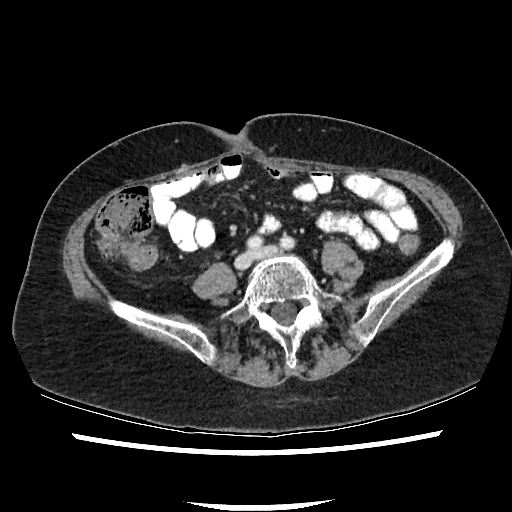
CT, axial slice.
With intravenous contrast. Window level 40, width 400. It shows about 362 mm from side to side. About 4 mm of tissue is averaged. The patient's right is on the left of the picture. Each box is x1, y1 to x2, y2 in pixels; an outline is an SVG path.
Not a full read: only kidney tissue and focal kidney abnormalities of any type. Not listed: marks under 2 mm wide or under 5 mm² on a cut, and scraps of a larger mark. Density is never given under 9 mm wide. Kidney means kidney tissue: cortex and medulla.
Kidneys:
This slice is about 3 cm below the level of the kidneys and shows no kidney.